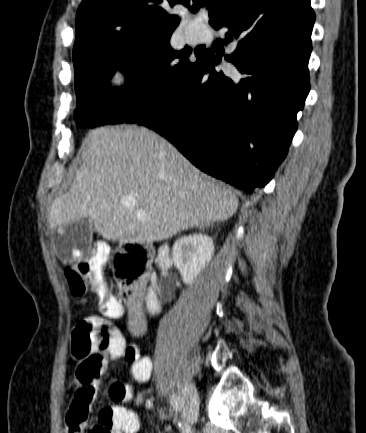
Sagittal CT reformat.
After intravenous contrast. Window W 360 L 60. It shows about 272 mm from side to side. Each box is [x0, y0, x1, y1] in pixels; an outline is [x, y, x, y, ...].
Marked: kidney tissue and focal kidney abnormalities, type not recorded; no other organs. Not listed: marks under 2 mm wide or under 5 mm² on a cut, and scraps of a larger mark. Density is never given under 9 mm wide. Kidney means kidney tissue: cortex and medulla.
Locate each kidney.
Right kidney tissue: in two parts, outline [149, 290, 155, 290, 156, 291, 155, 294, 157, 297, 155, 303, 160, 307, 157, 312, 152, 312, 149, 310, 149, 304, 146, 302, 146, 297, 148, 295] and outline [191, 234, 206, 234, 212, 238, 212, 246, 214, 248, 214, 252, 206, 262, 203, 272, 200, 276, 197, 276, 186, 282, 183, 280, 178, 269, 174, 264, 173, 248, 179, 238, 182, 236, 189, 236].
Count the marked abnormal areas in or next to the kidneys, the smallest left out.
None to list on this cut.